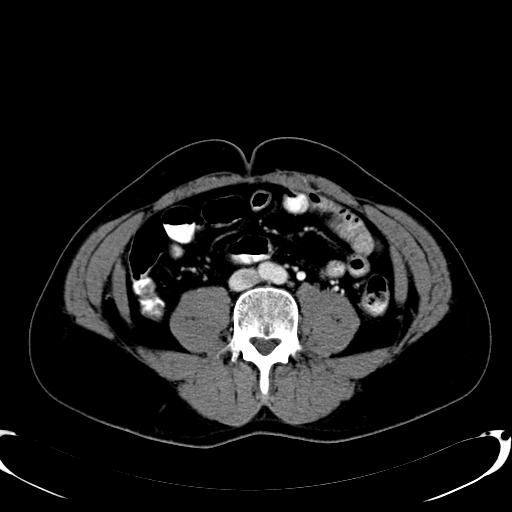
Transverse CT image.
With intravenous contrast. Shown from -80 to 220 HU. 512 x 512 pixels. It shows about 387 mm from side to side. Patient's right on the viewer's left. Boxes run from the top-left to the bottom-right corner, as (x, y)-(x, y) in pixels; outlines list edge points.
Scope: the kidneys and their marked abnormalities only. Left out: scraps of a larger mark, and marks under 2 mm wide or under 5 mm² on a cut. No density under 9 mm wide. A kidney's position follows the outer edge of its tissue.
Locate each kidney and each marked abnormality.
No kidney is on this slice, which lies roughly 6 cm below the level of the kidney.